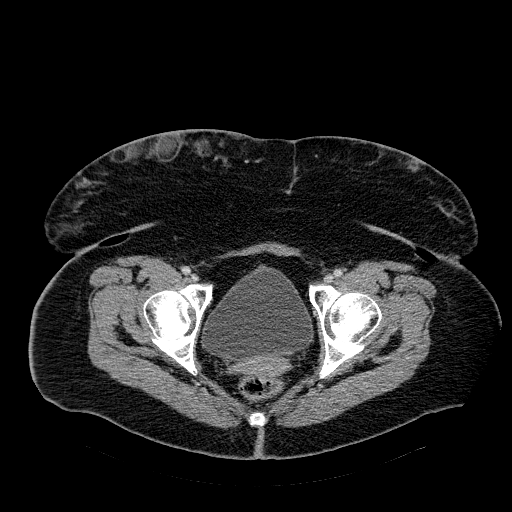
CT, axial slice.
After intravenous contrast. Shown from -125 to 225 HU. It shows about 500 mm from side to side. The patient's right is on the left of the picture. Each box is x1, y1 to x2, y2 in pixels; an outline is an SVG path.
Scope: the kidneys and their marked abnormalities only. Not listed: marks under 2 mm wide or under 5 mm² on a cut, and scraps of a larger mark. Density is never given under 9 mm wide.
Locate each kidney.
The slice lies below the level of the kidneys, by roughly 21 cm; no kidney tissue is cut.
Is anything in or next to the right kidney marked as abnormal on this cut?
No.
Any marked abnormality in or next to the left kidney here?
No.